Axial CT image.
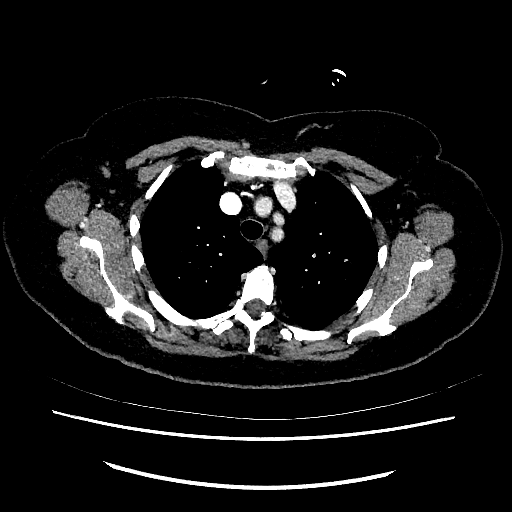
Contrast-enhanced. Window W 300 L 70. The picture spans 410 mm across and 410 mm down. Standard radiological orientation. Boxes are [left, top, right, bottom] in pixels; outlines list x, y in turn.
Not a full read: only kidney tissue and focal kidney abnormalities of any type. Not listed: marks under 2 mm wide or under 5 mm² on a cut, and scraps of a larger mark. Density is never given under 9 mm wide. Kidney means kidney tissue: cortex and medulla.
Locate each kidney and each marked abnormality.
This slice is about 20 cm above the level of the kidneys and shows no kidney.